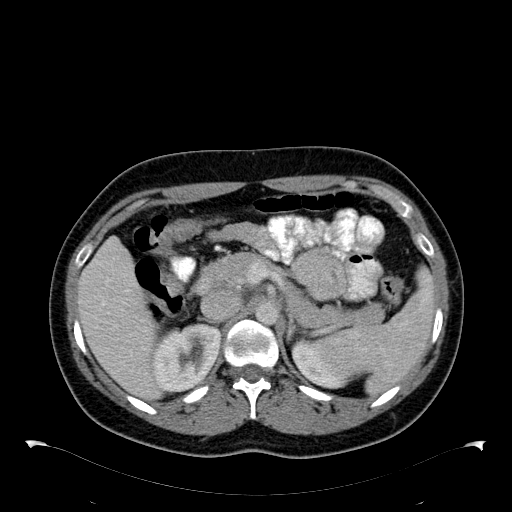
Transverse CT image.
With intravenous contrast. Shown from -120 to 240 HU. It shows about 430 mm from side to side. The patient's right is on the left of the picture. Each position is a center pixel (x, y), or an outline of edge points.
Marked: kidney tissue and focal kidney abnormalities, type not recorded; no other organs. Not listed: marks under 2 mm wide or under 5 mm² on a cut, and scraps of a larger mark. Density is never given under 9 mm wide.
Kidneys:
Right kidney tissue: outline (193, 325) (206, 325) (209, 327) (213, 327) (214, 329) (220, 329) (221, 340) (216, 362) (214, 363) (210, 373) (193, 388) (183, 392) (168, 392) (170, 391) (161, 387) (158, 384) (154, 374) (154, 361) (157, 346) (163, 337) (166, 336) (169, 332) (175, 330) (181, 331) (186, 327), at the level of its upper pole. Left kidney tissue: outline (299, 342) (316, 343) (319, 356) (333, 370) (344, 378) (345, 385) (342, 387) (331, 389) (329, 387) (316, 385) (315, 383) (308, 380) (296, 366) (292, 356) (293, 346), cut through its upper pole.
No focal abnormality is marked in either kidney on this image.